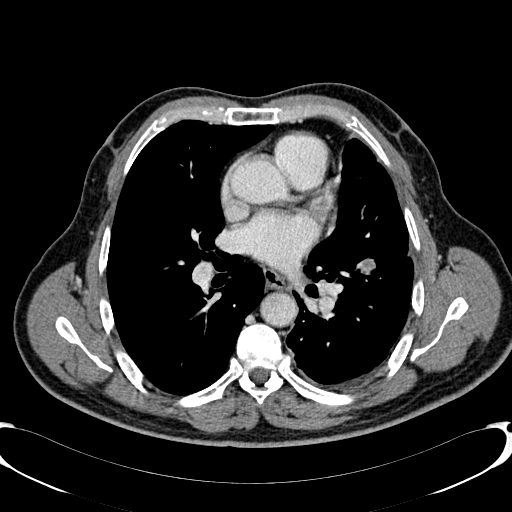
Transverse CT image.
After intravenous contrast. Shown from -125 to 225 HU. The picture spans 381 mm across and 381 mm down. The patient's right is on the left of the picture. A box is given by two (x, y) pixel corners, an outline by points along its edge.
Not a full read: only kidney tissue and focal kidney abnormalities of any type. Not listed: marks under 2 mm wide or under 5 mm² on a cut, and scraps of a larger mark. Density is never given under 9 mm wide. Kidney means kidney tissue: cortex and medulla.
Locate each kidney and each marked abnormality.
No kidney is on this slice, which lies roughly 15 cm above the level of the kidneys.